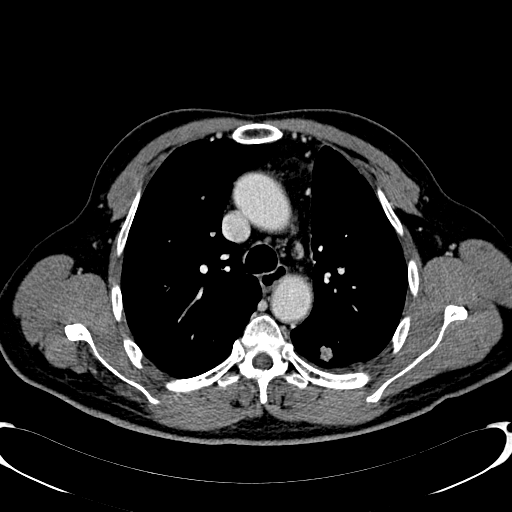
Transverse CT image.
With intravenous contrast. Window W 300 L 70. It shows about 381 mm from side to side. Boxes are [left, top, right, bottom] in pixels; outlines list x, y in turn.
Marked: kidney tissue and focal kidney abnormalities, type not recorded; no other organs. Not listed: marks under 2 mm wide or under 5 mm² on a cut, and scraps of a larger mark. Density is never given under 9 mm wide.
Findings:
No kidney is on this slice, which lies roughly 20 cm above the level of the kidneys.